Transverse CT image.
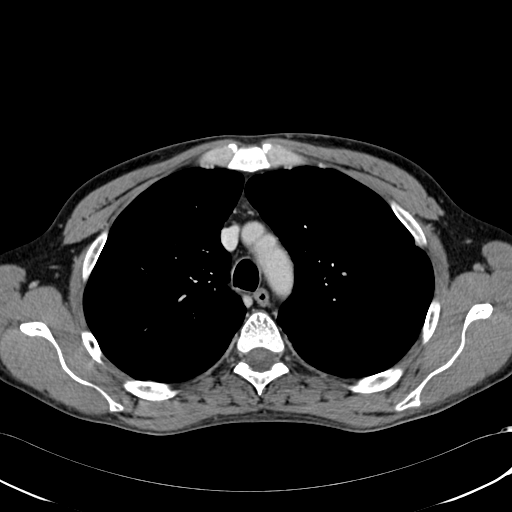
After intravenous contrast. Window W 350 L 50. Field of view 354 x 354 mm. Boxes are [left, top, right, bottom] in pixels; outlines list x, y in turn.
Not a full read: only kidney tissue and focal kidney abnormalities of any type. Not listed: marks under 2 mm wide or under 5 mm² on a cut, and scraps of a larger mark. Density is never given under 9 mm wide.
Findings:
No kidney is on this slice, which lies roughly 22 cm above the level of the kidneys.